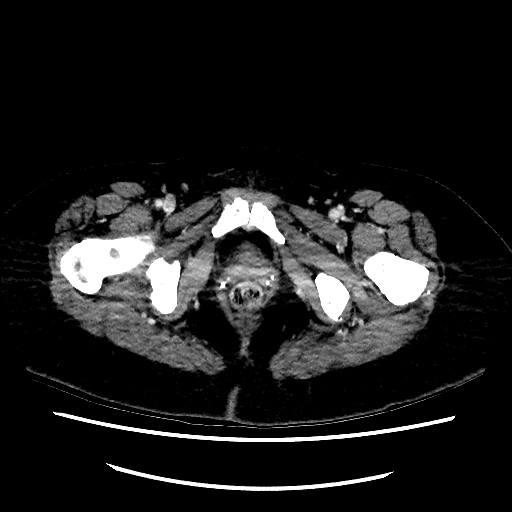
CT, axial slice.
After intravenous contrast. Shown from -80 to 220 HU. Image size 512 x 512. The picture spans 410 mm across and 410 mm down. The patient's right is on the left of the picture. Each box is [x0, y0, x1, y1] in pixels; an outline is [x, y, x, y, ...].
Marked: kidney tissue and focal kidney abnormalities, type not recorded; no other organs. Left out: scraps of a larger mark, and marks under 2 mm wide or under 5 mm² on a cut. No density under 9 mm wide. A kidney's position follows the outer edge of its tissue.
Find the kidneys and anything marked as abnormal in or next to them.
No kidney is on this slice, which lies roughly 16 cm below the level of the kidneys.